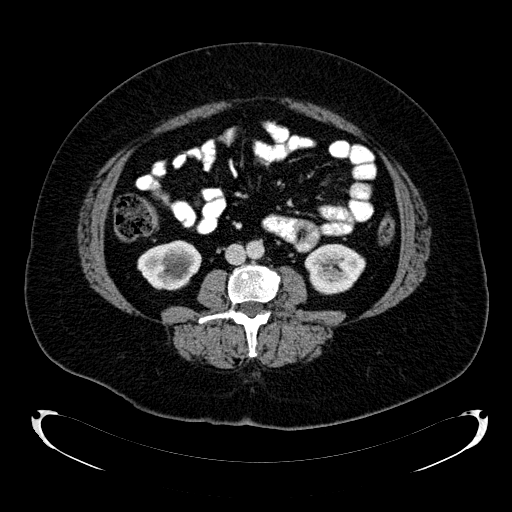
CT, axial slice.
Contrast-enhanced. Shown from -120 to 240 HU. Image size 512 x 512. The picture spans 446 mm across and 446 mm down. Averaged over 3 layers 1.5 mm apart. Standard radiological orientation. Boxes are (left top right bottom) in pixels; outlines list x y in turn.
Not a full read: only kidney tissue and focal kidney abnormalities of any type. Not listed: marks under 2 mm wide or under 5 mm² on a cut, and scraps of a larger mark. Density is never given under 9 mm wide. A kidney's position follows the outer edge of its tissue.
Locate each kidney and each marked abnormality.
Right kidney (136 238 203 292), at the level of its lower third. Left kidney tissue: (303 242 367 296), at the level of its lower third.
Lesion of the right kidney, at (161 279 168 284); only its edge is cut here.
The right kidney has a lesion of 26 mm, medial part, at (162 252 192 280); attenuation near 25 HU, lower than the kidney tissue beside it (about 150 HU).
The left kidney shows no marked lesion here.